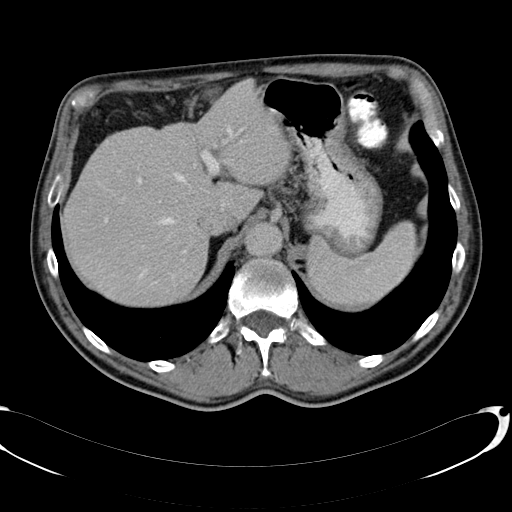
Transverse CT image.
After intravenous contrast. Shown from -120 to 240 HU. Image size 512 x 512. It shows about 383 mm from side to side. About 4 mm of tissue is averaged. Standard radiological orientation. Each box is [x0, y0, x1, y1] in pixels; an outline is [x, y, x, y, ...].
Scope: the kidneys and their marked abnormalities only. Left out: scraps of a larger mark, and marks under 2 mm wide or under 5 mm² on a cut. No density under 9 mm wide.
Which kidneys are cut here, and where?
No kidney is on this slice, which lies less than 3 cm above the level of the kidneys.
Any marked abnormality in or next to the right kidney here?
No.
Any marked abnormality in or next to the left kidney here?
No.